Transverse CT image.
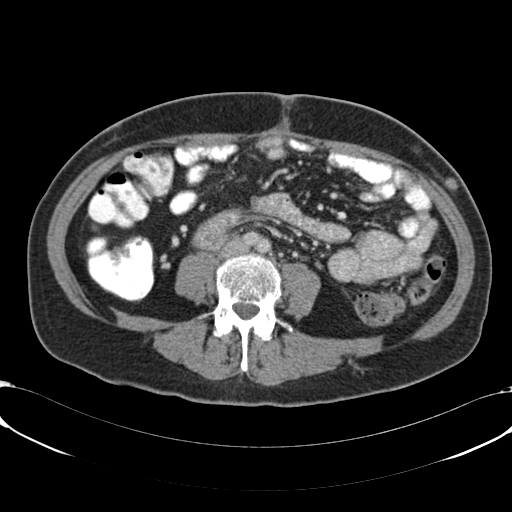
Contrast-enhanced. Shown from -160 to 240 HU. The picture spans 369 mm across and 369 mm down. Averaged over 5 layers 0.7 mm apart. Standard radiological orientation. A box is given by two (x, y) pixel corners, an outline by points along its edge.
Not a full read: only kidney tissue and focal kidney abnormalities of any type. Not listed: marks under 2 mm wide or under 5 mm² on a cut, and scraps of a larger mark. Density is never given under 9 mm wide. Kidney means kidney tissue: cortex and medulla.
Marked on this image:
This slice is less than 3 cm below the level of the kidneys and shows no kidney.